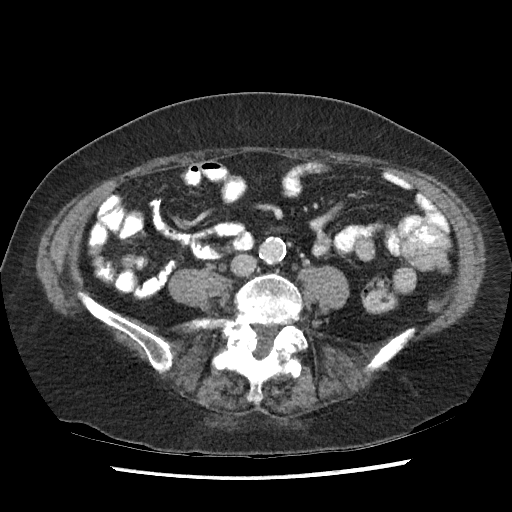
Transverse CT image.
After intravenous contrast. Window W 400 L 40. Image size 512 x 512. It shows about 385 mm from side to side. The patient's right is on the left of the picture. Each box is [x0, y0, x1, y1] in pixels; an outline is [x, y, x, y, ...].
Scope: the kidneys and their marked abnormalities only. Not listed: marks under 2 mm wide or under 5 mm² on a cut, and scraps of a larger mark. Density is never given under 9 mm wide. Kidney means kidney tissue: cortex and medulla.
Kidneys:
The slice lies below the level of the kidneys, by about 3 cm; no kidney tissue is cut.